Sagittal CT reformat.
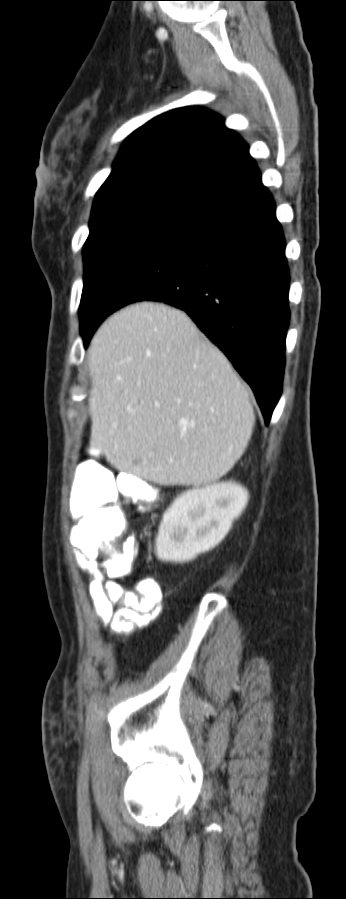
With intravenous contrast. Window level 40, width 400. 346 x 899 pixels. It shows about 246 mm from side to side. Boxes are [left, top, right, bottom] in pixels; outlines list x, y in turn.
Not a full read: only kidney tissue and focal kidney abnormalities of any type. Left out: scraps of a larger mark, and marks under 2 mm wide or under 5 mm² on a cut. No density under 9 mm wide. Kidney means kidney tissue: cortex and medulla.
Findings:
Right kidney tissue: outline [229, 483, 240, 485, 246, 491, 249, 498, 246, 502, 246, 506, 243, 511, 235, 519, 229, 530, 221, 540, 211, 548, 206, 549, 186, 560, 161, 559, 156, 553, 159, 530, 163, 522, 165, 513, 169, 510, 175, 500, 178, 497, 196, 489, 204, 489, 211, 485].
No focal abnormality is recorded in the right kidney on this cut.